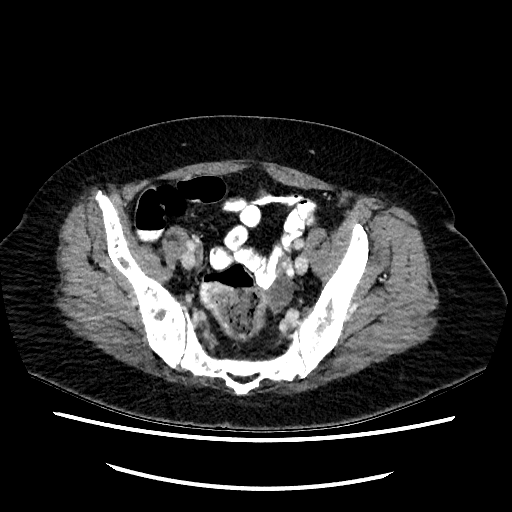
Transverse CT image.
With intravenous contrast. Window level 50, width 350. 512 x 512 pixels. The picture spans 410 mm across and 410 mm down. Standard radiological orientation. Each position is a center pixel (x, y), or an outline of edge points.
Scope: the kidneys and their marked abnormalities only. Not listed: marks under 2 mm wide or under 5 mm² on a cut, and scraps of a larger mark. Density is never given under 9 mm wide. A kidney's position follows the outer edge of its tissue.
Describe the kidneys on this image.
This slice is about 7 cm below the level of the kidneys and shows no kidney.